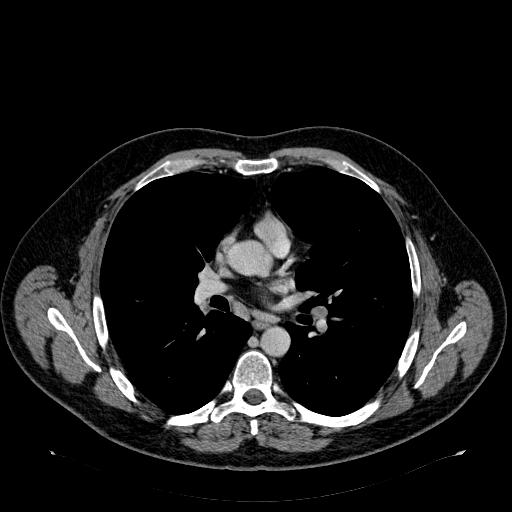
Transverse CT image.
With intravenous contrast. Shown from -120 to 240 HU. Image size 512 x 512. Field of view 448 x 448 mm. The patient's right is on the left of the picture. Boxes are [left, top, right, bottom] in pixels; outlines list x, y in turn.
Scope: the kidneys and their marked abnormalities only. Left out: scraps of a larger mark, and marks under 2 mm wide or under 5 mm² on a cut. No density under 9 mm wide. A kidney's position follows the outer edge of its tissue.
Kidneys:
This slice is about 15 cm above the level of the kidneys and shows no kidney.